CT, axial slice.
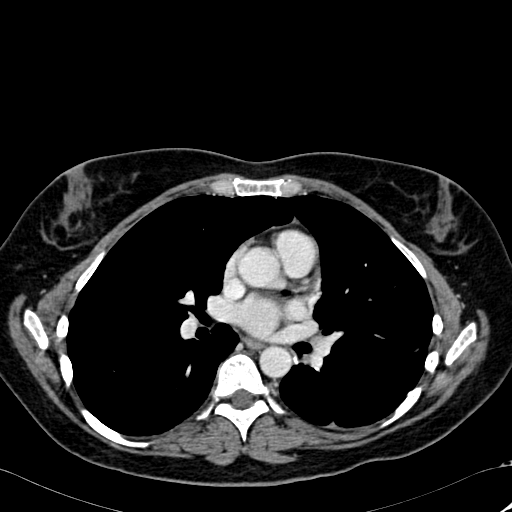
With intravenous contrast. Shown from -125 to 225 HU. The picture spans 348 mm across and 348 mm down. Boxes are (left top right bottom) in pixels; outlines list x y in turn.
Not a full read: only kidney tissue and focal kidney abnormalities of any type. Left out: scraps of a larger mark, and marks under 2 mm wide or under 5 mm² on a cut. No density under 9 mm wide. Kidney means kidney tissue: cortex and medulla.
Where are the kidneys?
The slice lies above the level of the kidneys, by about 12 cm; no kidney tissue is cut.
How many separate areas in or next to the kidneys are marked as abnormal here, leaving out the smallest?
None.